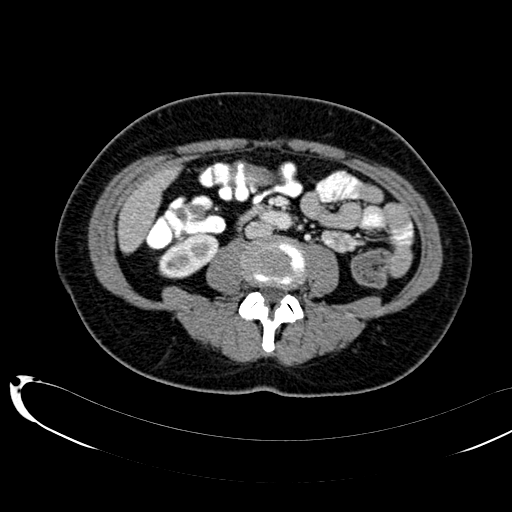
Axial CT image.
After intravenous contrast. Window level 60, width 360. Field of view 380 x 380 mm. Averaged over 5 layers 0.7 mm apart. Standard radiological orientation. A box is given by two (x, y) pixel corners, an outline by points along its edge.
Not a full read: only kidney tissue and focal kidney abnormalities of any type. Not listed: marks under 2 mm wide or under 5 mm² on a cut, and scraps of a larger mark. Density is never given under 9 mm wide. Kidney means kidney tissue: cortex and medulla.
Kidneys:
Right kidney tissue: outline (201, 236) (209, 236) (217, 242) (217, 251) (208, 262) (191, 274) (181, 278) (170, 278) (164, 276) (159, 271) (159, 264) (161, 260) (173, 246) (180, 243) (184, 243) (190, 237), cut through its lower third. The left kidney is not seen on this cut.
The right kidney shows no marked lesion here.